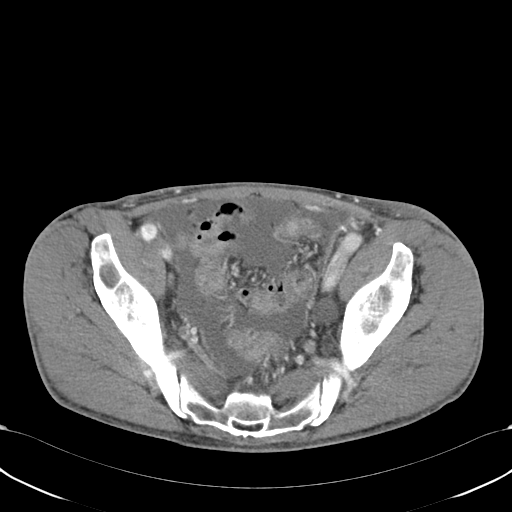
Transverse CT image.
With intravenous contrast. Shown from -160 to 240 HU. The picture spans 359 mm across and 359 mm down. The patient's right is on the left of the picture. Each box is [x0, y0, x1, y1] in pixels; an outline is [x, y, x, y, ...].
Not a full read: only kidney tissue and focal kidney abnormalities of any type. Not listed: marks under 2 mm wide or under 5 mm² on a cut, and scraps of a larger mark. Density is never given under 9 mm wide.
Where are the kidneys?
The slice lies below the level of the kidney, by about 10 cm; no kidney tissue is cut.
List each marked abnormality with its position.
None.